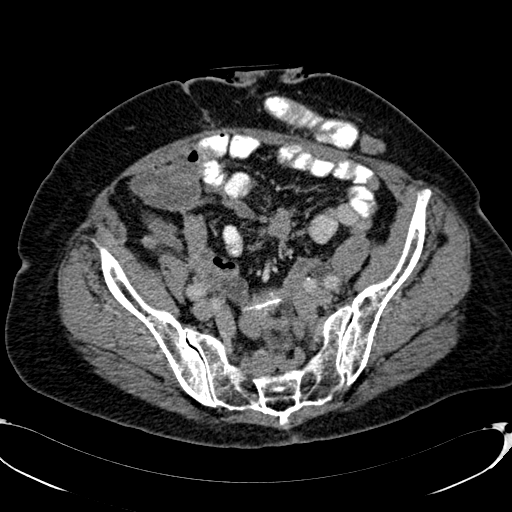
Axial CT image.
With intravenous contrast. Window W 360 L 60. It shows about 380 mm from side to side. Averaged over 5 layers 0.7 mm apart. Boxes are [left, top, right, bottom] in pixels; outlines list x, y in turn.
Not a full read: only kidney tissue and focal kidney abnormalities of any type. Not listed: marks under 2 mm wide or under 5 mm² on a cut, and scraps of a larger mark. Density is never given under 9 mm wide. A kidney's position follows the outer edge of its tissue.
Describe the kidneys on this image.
This slice is about 5 cm below the level of the kidneys and shows no kidney.